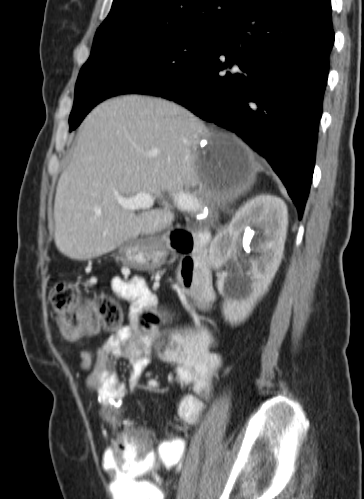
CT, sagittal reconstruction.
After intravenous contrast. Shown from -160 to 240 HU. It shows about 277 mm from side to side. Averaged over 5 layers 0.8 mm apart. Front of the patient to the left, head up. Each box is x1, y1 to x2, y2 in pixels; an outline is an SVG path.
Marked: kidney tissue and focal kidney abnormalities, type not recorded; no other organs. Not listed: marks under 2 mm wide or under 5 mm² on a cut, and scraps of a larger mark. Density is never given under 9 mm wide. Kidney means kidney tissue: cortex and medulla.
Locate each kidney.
Right kidney x1=206 y1=192 x2=290 y2=325.
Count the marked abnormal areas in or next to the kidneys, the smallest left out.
None.
No lesion is recorded in the right kidney on this cut.